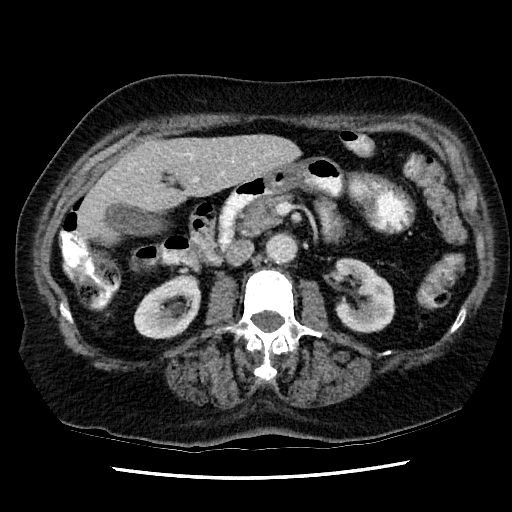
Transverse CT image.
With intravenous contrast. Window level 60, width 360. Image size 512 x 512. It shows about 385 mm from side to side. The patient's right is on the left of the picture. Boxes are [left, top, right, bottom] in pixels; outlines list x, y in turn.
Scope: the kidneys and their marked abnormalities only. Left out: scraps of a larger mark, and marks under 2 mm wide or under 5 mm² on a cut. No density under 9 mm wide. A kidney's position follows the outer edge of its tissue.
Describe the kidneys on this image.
Right kidney [132, 275, 202, 340]. The left renal parenchyma is at [333, 257, 396, 335], at the level of its interpolar region.
No abnormality is recorded in either kidney on this cut.